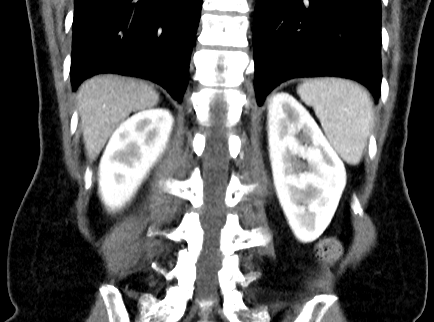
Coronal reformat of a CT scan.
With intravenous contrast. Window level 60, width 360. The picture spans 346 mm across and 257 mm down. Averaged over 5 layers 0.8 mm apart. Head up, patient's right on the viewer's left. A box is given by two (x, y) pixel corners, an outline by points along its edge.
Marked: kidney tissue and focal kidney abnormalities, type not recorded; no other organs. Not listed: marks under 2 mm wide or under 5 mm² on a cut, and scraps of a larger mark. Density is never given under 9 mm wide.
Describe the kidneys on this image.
Right kidney (96, 107)-(176, 213). Left kidney tissue: (265, 90)-(348, 244).
No abnormality is recorded in either kidney on this cut.